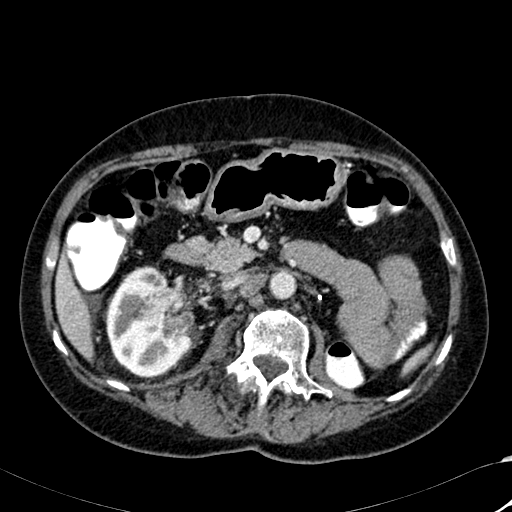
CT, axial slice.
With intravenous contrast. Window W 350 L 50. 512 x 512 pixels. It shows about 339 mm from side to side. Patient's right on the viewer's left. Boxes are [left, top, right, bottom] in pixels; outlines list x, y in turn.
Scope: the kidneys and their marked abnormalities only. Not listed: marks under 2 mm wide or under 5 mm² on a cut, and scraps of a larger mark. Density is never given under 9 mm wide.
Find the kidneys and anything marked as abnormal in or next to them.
Right kidney tissue: outline [146, 268, 152, 268, 163, 274, 172, 288, 174, 294, 185, 294, 184, 301, 181, 299, 178, 301, 184, 303, 177, 303, 175, 305, 176, 306, 172, 306, 176, 307, 177, 312, 183, 315, 182, 318, 187, 323, 189, 323, 191, 321, 191, 318, 189, 314, 195, 314, 195, 323, 197, 325, 197, 329, 201, 334, 200, 339, 197, 342, 197, 346, 194, 350, 186, 352, 172, 366, 170, 366, 160, 374, 154, 376, 140, 376, 129, 370, 121, 363, 113, 351, 113, 346, 108, 336, 108, 316, 110, 312, 110, 305, 117, 294, 118, 289, 136, 271]; the slice crosses its interpolar region. The left renal fossa holds no kidney.
The right kidney has an abnormality of 7 x 5 mm, medial part, at [181, 313, 192, 324].